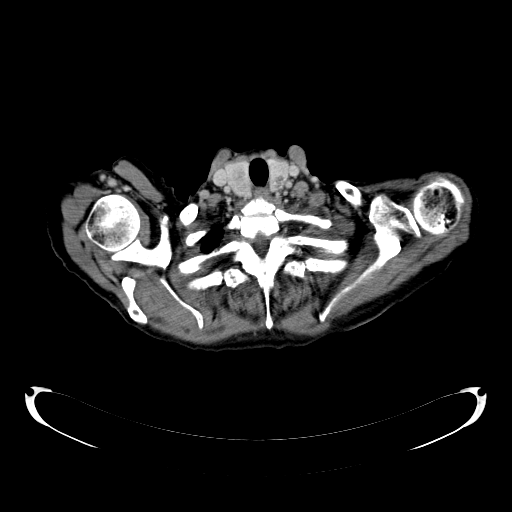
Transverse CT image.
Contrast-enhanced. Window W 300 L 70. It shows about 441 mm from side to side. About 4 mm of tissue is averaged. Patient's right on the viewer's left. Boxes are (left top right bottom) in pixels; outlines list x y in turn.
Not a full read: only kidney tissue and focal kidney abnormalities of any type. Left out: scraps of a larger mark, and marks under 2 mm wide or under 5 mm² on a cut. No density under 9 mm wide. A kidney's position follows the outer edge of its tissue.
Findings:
No kidney is on this slice, which lies about 22 cm above the level of the kidneys.